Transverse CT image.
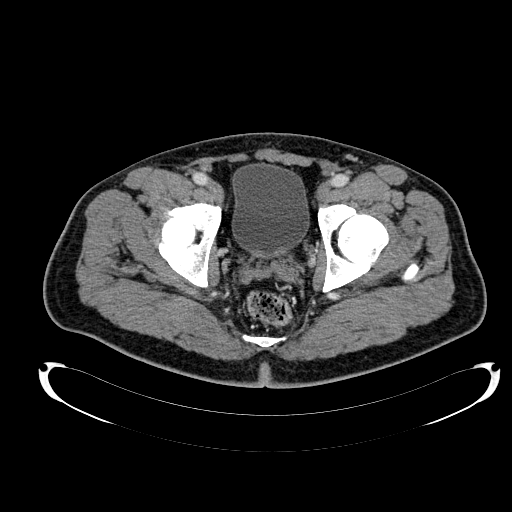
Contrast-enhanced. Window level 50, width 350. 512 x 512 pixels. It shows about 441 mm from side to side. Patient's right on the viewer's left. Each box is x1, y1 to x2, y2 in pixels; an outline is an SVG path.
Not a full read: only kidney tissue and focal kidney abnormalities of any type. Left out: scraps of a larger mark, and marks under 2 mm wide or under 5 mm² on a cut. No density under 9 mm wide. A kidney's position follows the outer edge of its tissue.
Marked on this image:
This slice is roughly 15 cm below the level of the kidneys and shows no kidney.